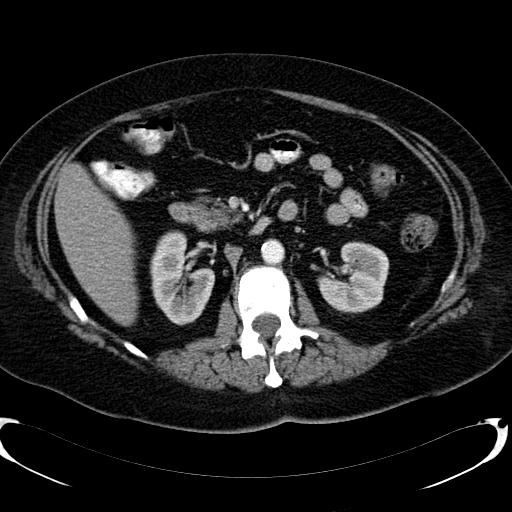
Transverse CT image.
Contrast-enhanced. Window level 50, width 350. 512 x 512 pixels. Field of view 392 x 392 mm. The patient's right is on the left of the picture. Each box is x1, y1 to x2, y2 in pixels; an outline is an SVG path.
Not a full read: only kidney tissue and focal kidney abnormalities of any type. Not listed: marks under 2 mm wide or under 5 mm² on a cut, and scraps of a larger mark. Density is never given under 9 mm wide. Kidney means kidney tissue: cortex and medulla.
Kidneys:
The right renal parenchyma is at x1=150 y1=231 x2=217 y2=327. The left renal parenchyma is at x1=316 y1=240 x2=391 y2=314, at the level of its middle third.
No focal lesion is recorded in either kidney on this cut.